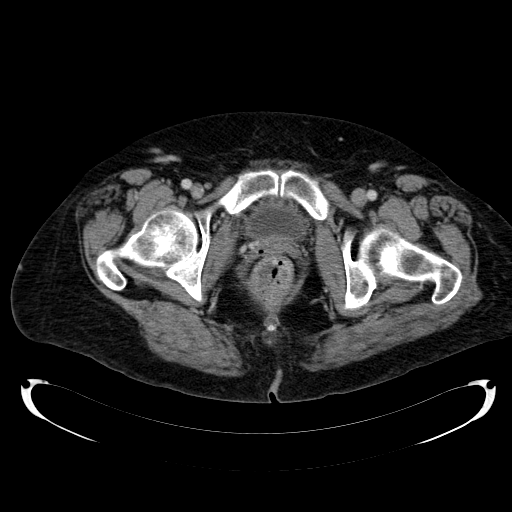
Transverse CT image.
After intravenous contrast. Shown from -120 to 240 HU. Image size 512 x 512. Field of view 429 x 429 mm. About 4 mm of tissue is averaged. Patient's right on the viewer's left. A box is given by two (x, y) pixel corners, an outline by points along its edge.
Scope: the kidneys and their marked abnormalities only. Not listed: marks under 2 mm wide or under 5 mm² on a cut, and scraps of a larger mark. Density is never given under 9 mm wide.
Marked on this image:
No kidney is on this slice, which lies about 18 cm below the level of the kidney.